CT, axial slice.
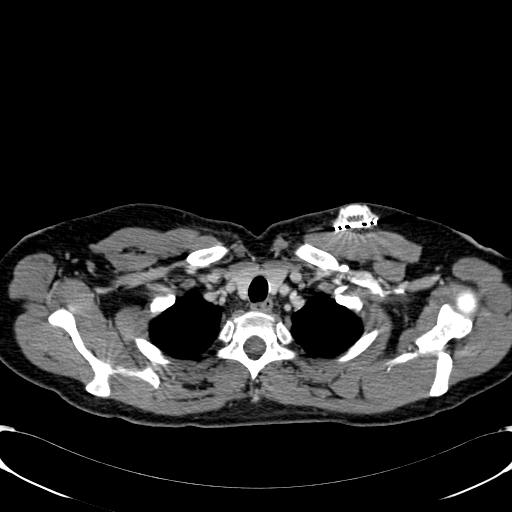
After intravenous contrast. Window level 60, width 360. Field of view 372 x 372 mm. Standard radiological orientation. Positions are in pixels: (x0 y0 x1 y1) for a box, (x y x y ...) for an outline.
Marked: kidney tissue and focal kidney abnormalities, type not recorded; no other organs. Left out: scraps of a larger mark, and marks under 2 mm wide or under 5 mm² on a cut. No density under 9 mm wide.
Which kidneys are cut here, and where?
This slice is roughly 21 cm above the level of the kidneys and shows no kidney.
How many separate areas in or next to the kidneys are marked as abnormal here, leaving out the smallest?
None.